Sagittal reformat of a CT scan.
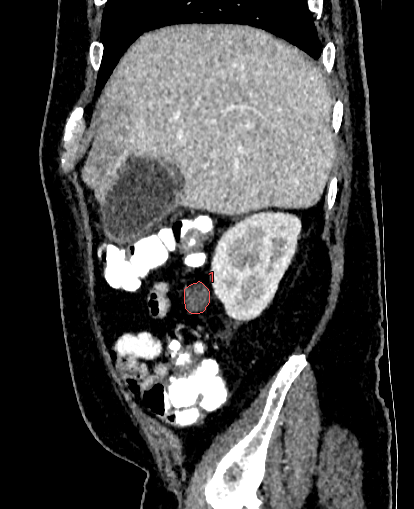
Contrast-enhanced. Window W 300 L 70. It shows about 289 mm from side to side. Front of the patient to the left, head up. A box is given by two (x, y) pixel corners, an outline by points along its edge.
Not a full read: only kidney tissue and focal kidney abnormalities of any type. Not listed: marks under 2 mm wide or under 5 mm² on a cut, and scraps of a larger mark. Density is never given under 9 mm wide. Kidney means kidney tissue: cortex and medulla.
Right kidney (208, 211)-(303, 323).
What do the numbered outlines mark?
1. The right kidney has a lesion of 21 x 17 mm, anterior lower third, mean about 35 HU, hypodense to the adjacent parenchyma (150 HU).